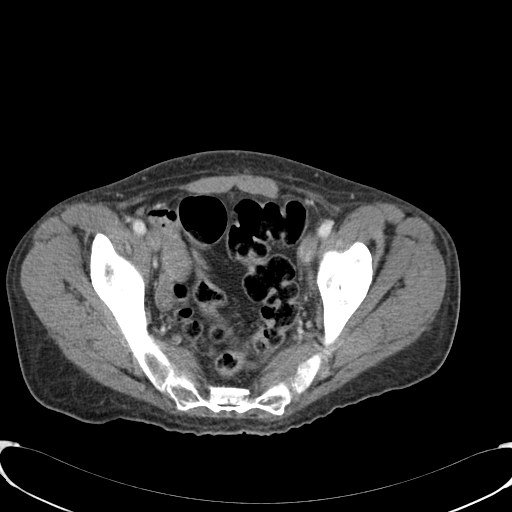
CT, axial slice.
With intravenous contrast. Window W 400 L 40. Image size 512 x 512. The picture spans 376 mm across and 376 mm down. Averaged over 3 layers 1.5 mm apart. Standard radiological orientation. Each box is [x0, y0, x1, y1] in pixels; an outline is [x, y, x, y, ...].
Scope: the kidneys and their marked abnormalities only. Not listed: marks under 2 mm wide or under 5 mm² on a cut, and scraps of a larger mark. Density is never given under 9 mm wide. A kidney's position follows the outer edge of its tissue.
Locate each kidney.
The slice lies below the level of the kidneys, by about 12 cm; no kidney tissue is cut.
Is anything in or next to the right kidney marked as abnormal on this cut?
No.
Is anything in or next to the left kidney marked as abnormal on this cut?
No.